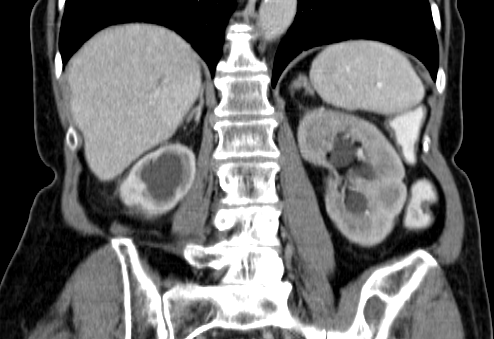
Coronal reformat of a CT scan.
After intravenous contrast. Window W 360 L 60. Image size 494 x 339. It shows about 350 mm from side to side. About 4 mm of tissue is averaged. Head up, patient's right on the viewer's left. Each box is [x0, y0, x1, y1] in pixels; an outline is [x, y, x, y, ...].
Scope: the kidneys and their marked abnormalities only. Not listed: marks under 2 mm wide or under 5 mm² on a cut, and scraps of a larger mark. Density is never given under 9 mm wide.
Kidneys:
The right renal parenchyma is at [117, 140, 198, 220]. Left kidney [296, 105, 409, 248].
No focal abnormality is marked in either kidney on this image.